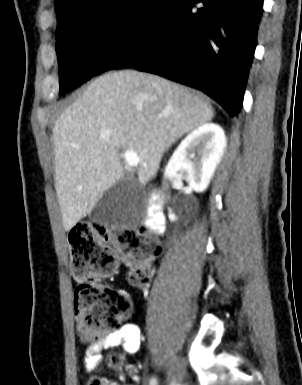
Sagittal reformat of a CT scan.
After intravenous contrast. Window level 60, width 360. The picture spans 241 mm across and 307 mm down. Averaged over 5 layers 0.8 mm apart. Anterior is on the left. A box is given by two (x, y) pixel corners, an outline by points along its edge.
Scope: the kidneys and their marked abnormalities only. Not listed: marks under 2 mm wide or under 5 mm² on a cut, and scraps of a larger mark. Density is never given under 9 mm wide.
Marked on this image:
Right kidney tissue: in two parts, (159, 182)-(171, 203) and outline (206, 123) (214, 123) (224, 130) (226, 135) (226, 148) (206, 190) (202, 193) (194, 192) (188, 186) (188, 182) (186, 179) (182, 176) (176, 176) (165, 181) (164, 171) (177, 146) (192, 130).
No focal abnormality is marked in the right kidney on this image.